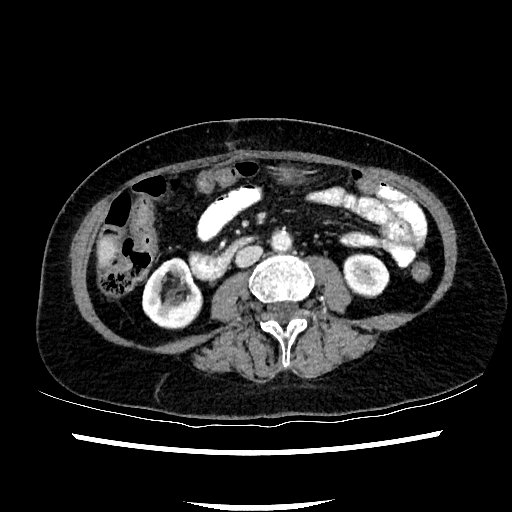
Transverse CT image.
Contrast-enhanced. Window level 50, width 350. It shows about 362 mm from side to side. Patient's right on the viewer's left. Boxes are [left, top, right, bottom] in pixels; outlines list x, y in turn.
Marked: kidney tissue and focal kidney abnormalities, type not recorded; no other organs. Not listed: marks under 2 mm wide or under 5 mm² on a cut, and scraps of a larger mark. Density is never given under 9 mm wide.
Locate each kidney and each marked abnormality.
The right renal parenchyma is at [140, 256, 204, 329]; the slice crosses its lower third. Left kidney tissue: [342, 253, 390, 298], cut through its lower third.
No focal abnormality is marked in either kidney on this image.